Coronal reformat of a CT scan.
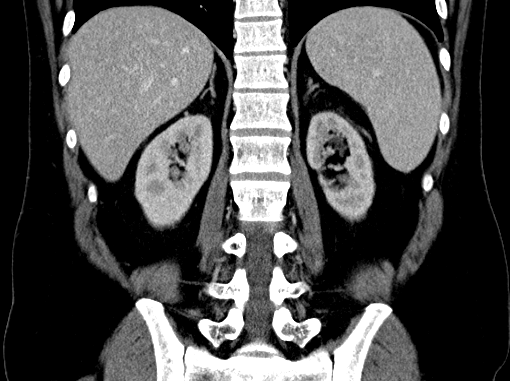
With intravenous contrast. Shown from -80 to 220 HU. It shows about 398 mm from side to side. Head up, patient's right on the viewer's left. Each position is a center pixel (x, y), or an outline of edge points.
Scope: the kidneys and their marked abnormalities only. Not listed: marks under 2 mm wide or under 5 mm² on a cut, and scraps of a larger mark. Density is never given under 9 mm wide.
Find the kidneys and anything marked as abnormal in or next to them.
Right kidney tissue: outline (187, 115) (204, 115) (209, 119) (212, 129) (212, 156) (209, 173) (205, 181) (196, 193) (189, 208) (181, 219) (171, 225) (158, 227) (151, 223) (136, 196) (136, 174) (138, 172) (139, 161) (146, 147) (154, 138) (173, 123). Left kidney tissue: outline (322, 112) (335, 112) (341, 115) (358, 131) (363, 139) (365, 148) (372, 163) (373, 176) (375, 182) (375, 193) (371, 206) (365, 216) (361, 219) (347, 219) (331, 206) (324, 193) (323, 186) (318, 178) (318, 174) (309, 164) (306, 152) (306, 139) (309, 131) (310, 121) (315, 114).
No focal abnormality is marked in either kidney on this image.